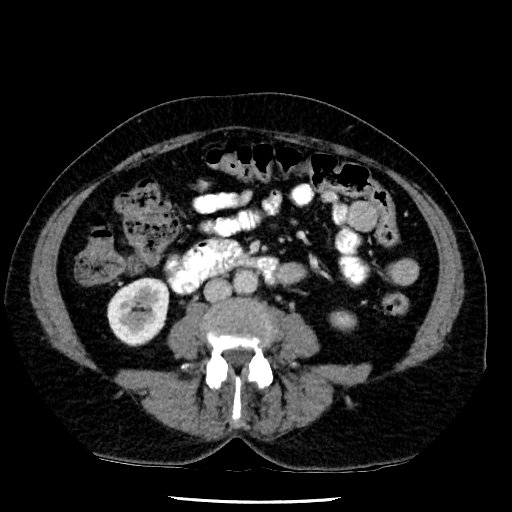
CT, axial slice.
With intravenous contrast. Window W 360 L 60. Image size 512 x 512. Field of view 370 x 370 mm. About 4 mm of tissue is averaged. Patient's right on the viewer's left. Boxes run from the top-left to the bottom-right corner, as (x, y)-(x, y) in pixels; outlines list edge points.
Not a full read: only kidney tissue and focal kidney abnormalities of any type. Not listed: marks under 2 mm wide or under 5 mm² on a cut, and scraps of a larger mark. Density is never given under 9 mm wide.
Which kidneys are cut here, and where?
Right kidney tissue: outline (144, 278) (158, 279) (162, 283) (161, 284) (168, 289) (169, 296) (167, 311) (161, 328) (154, 336) (144, 343) (131, 344) (120, 338) (111, 327) (108, 318) (108, 307) (114, 296) (121, 289); the slice crosses its lower third. Left kidney tissue: outline (340, 313) (347, 314) (353, 319) (353, 324) (350, 327) (339, 327) (335, 323) (334, 319) (335, 316), cut through its lower third.
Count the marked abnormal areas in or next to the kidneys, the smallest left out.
None.
No lesion is recorded in either kidney on this cut.